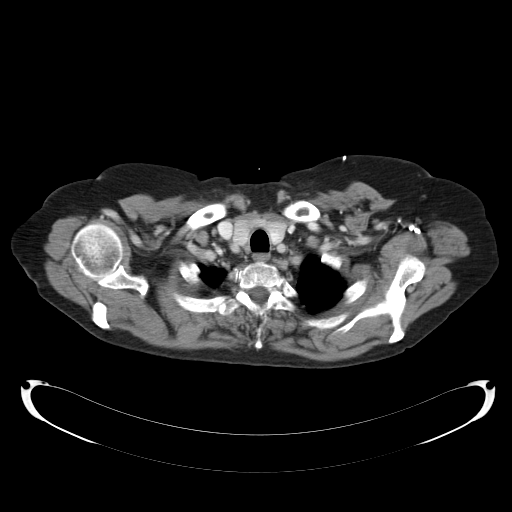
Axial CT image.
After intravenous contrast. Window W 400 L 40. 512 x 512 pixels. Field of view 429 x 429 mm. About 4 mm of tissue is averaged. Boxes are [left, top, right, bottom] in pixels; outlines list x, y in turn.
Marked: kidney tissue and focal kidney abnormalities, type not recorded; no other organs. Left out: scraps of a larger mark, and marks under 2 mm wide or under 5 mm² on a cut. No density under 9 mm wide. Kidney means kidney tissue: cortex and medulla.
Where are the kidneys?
This slice is roughly 23 cm above the level of the kidney and shows no kidney.
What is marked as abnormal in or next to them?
None.